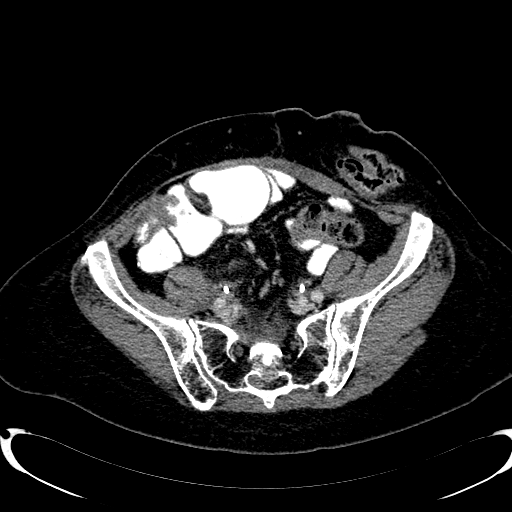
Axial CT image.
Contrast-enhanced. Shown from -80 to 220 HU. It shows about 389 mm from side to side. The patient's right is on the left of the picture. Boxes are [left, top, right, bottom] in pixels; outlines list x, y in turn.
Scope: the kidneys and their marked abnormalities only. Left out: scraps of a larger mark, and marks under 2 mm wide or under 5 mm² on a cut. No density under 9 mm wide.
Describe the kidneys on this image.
The slice lies below the level of the kidneys, by roughly 9 cm; no kidney tissue is cut.